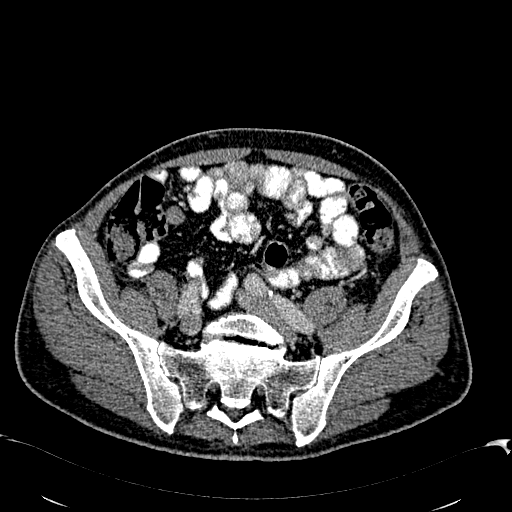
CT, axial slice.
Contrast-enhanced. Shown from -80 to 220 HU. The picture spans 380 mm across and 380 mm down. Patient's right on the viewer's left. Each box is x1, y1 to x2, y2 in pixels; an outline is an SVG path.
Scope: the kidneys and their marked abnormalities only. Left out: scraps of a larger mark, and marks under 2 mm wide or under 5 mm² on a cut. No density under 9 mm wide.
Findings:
This slice is less than 3 cm below the level of the kidneys and shows no kidney.